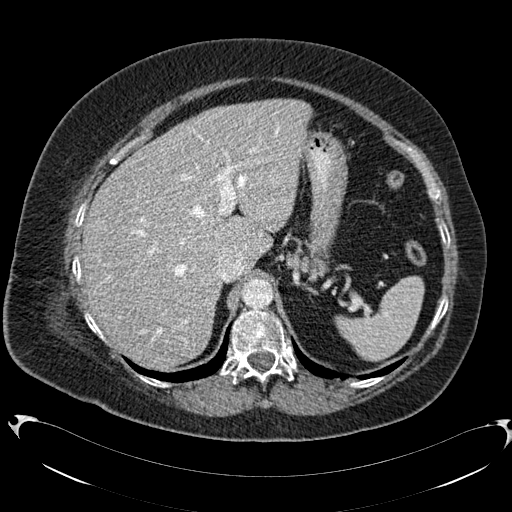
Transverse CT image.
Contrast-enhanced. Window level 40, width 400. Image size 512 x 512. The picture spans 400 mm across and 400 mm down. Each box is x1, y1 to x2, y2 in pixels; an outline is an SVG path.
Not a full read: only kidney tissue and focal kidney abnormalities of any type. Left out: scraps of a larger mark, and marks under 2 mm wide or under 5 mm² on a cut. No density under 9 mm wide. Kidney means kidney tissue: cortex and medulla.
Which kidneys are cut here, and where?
This slice is less than 3 cm above the level of the kidneys and shows no kidney.
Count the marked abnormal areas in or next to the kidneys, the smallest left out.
None.